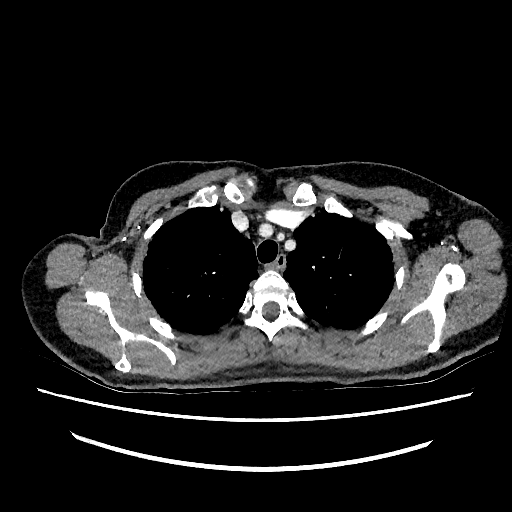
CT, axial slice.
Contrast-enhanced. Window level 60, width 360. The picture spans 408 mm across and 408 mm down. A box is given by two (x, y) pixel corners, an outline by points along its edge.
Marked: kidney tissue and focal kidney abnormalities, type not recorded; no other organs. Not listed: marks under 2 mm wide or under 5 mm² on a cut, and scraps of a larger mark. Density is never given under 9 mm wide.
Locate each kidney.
This slice is roughly 22 cm above the level of the kidneys and shows no kidney.
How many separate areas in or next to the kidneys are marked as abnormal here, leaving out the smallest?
None.